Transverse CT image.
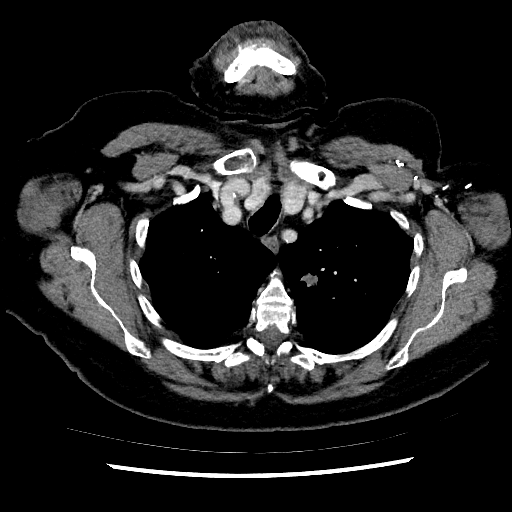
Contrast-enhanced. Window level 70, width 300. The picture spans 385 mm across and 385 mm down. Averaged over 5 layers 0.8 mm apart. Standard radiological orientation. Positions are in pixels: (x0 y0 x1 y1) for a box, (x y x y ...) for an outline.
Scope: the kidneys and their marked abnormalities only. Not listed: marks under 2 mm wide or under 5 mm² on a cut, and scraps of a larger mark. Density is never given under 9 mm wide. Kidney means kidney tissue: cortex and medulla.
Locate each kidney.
No kidney is on this slice, which lies about 17 cm above the level of the kidneys.
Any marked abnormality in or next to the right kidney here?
No.
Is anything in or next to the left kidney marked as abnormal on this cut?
No.